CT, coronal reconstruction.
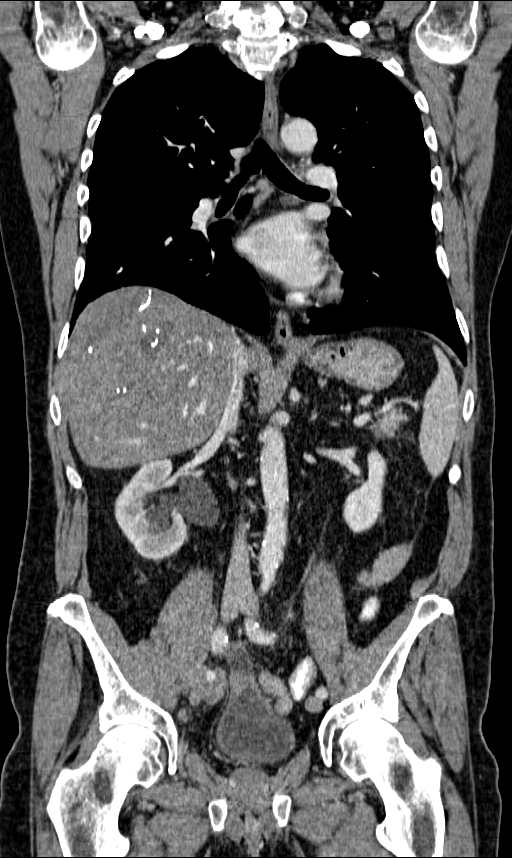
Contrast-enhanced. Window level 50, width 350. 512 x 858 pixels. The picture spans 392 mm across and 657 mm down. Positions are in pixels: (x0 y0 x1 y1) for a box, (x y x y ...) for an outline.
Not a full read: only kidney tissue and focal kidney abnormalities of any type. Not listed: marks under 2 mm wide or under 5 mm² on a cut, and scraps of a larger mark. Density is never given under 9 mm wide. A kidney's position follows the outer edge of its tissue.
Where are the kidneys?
The right renal parenchyma is at (113 456 189 564). Left kidney tissue: (342 449 389 535).
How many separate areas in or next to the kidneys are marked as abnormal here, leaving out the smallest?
None.
No lesion is recorded in either kidney on this cut.